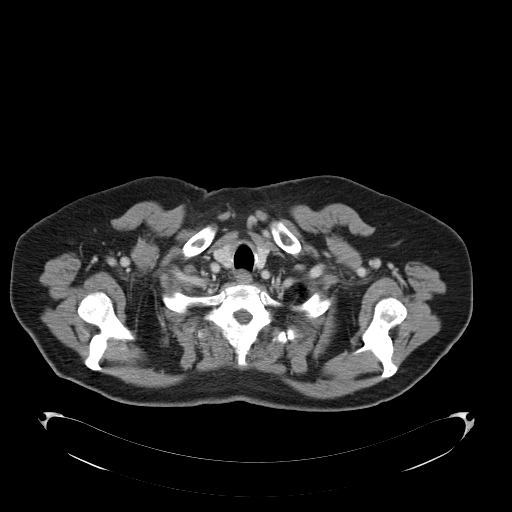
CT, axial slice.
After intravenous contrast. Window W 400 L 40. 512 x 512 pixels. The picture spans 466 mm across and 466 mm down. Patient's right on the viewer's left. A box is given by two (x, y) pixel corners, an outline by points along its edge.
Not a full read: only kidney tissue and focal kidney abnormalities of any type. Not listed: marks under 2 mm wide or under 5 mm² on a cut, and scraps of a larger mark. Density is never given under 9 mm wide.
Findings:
The slice lies above the level of the kidneys, by about 30 cm; no kidney tissue is cut.